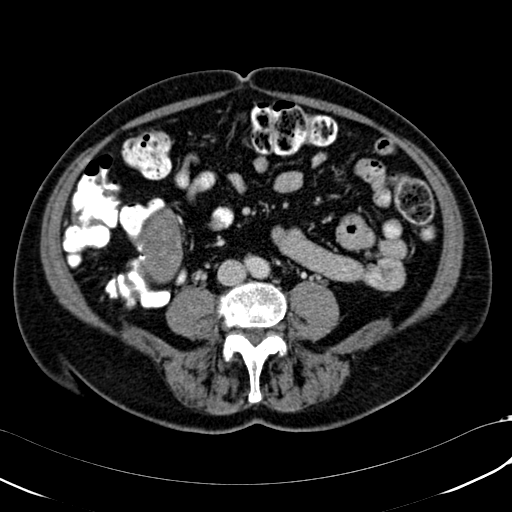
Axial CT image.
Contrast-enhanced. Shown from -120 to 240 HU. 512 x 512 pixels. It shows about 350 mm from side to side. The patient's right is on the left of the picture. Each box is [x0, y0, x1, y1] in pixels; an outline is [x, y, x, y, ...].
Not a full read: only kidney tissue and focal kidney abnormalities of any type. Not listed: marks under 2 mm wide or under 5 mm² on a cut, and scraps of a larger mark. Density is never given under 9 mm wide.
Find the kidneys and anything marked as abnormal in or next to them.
This slice is less than 3 cm below the level of the kidneys and shows no kidney.